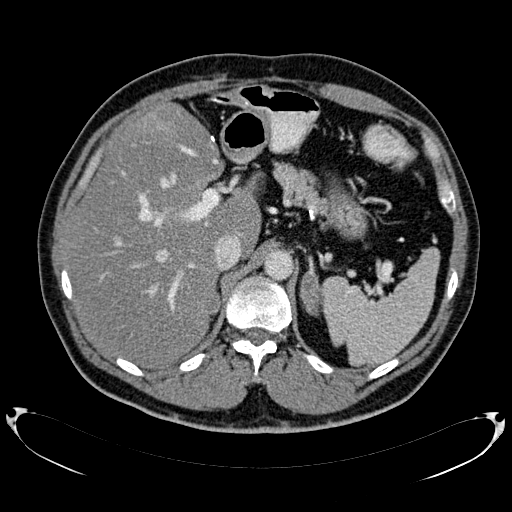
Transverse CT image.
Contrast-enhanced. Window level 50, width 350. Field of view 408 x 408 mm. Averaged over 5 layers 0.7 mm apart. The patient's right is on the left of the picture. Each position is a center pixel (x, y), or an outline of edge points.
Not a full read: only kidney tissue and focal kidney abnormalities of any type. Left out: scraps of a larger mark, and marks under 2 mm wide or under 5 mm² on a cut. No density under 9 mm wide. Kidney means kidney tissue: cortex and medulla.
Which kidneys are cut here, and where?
The slice lies above the level of the kidneys, by less than 3 cm; no kidney tissue is cut.
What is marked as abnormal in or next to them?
None.